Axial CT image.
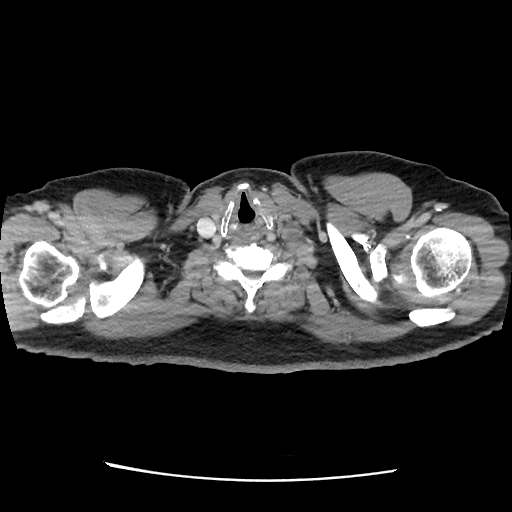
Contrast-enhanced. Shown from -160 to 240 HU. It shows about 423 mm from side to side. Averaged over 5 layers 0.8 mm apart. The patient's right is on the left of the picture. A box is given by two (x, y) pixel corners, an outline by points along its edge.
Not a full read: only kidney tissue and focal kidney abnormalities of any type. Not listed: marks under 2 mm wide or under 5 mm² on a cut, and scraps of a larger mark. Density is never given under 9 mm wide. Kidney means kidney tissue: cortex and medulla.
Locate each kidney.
This slice is roughly 30 cm above the level of the kidneys and shows no kidney.
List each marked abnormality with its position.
None.